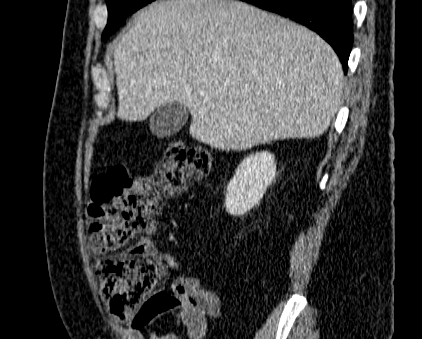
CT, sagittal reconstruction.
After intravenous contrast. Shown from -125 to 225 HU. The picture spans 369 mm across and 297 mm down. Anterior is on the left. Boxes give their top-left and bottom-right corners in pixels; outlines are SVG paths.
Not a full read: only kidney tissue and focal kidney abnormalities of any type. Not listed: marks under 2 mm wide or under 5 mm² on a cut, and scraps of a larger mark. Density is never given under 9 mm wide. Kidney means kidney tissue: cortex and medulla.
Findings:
Right kidney tissue: x1=225 y1=152 x2=279 y2=216.
No focal abnormality is marked in the right kidney on this image.